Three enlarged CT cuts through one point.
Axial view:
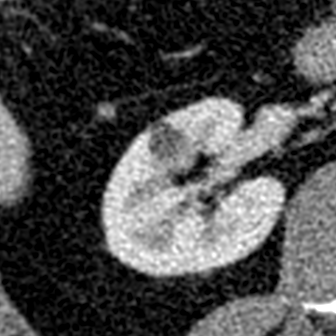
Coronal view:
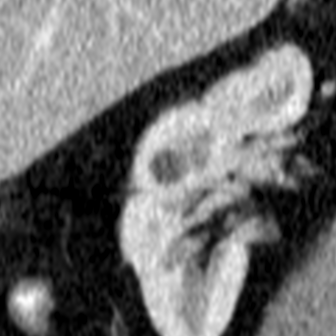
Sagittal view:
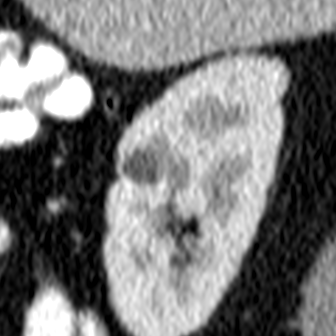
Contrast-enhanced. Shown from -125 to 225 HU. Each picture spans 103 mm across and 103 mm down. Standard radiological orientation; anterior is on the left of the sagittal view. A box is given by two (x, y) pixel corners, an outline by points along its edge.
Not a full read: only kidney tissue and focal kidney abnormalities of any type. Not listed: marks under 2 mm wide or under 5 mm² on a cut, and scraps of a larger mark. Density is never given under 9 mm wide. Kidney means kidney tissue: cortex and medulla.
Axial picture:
Right kidney tissue: outline (205, 99) (226, 99) (232, 102) (238, 110) (238, 127) (235, 134) (217, 152) (192, 155) (182, 165) (179, 173) (171, 181) (173, 189) (175, 191) (183, 191) (187, 194) (193, 201) (192, 210) (213, 211) (219, 205) (222, 205) (241, 183) (247, 180) (261, 180) (264, 177) (276, 177) (282, 183) (277, 218) (266, 240) (251, 255) (240, 261) (223, 264) (209, 270) (186, 270) (175, 275) (149, 275) (137, 269) (132, 264) (127, 264) (122, 259) (112, 255) (106, 246) (106, 232) (103, 229) (103, 198) (109, 186) (109, 175) (129, 147) (144, 137) (148, 138) (148, 153) (155, 160) (160, 162) (172, 160) (179, 155) (190, 144) (190, 140) (180, 130) (165, 120) (177, 110) (185, 110) (196, 102), cut through its middle third.
Lesion of the right kidney, anterior part, 14 x 12 mm, at (146, 119)-(192, 164); mean about 15 HU, close to water in density.
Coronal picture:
The right renal parenchyma is at (121, 41)-(316, 335).
Lesion of the right kidney, middle third, 13 x 12 mm, at (146, 148)-(192, 190).
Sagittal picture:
Right kidney tissue: outline (225, 58) (263, 58) (276, 60) (283, 69) (289, 72) (285, 94) (281, 98) (281, 134) (278, 157) (272, 178) (261, 202) (261, 212) (256, 220) (253, 240) (242, 254) (227, 287) (213, 305) (204, 321) (181, 335) (136, 335) (118, 311) (112, 276) (103, 257) (106, 245) (106, 212) (119, 174) (138, 187) (142, 188) (147, 184) (153, 184) (157, 181) (162, 161) (148, 150) (138, 150) (134, 154) (120, 159) (119, 148) (124, 142) (127, 133) (138, 122) (141, 114) (161, 101) (164, 98) (162, 93) (168, 87) (180, 78).
13 x 11 mm lesion of the right kidney, anterior middle third, at (119, 148)-(164, 190).
Axial (146, 119)-(192, 164), coronal (146, 148)-(192, 190) and sagittal (119, 148)-(164, 190) show the same lesion: right kidney, anterior middle third, transverse 13 mm, AP 13 mm, craniocaudal 12 mm.